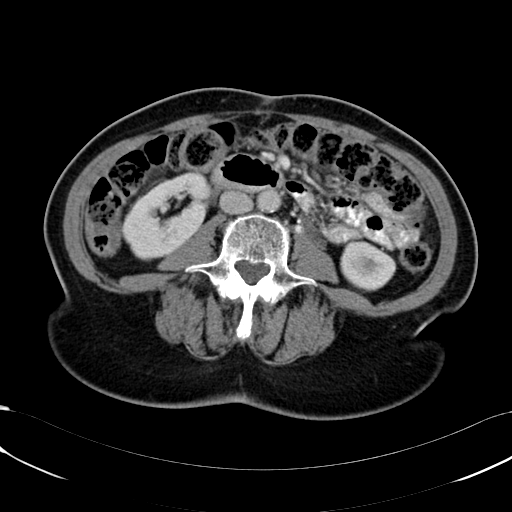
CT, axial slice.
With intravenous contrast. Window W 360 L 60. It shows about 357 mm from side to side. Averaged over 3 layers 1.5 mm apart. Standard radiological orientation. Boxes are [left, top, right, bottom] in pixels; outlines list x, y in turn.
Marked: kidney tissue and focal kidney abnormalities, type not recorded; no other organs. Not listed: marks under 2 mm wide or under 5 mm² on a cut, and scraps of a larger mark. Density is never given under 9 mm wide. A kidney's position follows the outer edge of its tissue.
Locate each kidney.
The right renal parenchyma is at [122, 172, 211, 262]. Left kidney tissue: [339, 240, 398, 292], at the level of its lower pole.
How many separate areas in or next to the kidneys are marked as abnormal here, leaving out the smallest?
None.
No focal abnormality is recorded in either kidney on this cut.